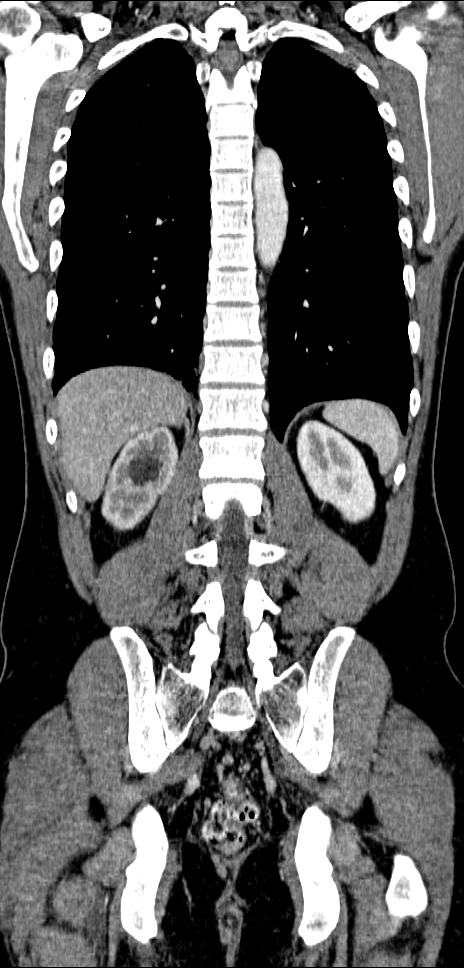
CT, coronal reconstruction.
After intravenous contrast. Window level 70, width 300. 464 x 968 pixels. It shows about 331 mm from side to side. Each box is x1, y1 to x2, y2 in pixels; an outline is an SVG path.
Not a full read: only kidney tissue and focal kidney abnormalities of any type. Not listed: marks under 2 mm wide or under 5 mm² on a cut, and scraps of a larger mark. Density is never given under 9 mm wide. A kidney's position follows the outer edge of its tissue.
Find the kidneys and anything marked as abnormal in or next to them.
Right kidney tissue: x1=100 y1=425 x2=180 y2=532. The left renal parenchyma is at x1=296 y1=419 x2=377 y2=524.
No focal abnormality is marked in either kidney on this image.